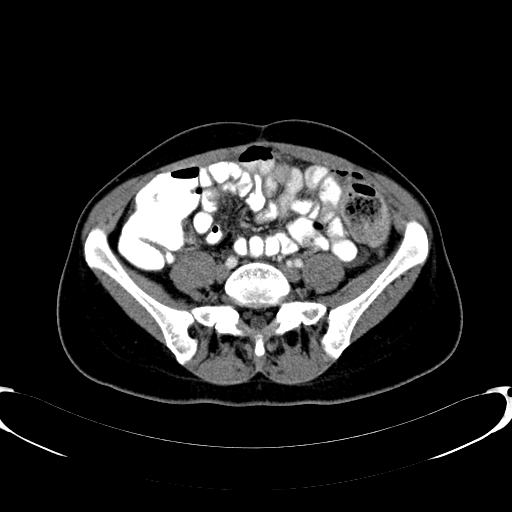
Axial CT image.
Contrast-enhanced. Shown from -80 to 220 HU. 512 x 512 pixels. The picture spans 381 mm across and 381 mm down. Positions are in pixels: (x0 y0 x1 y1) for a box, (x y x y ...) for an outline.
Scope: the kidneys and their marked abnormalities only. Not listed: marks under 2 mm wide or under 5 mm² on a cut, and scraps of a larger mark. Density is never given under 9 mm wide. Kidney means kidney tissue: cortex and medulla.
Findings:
This slice is about 4 cm below the level of the kidneys and shows no kidney.